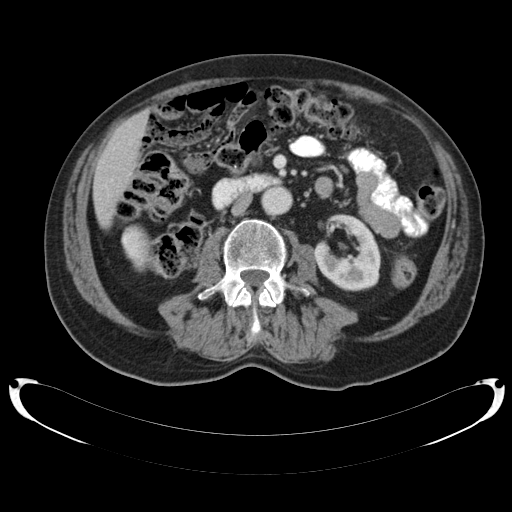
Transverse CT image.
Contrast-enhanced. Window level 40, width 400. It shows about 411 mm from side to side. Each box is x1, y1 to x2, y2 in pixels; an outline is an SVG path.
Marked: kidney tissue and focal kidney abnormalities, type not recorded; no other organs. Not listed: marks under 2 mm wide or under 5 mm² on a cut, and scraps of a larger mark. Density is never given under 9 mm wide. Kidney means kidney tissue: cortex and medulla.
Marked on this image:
Right kidney tissue: x1=120 y1=224 x2=146 y2=267. Left kidney tissue: x1=313 y1=213 x2=383 y2=292.
No focal lesion is recorded in either kidney on this cut.